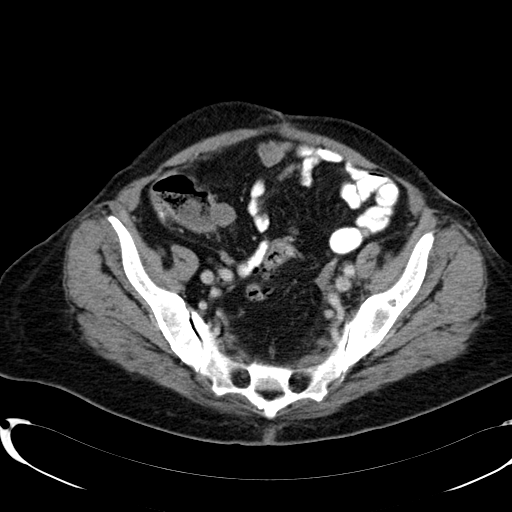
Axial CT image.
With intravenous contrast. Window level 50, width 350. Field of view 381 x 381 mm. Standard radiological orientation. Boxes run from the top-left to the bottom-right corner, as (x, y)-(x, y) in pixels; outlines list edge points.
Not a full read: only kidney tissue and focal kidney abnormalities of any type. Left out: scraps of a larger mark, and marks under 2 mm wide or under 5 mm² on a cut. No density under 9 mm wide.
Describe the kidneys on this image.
No kidney is on this slice, which lies roughly 9 cm below the level of the kidneys.